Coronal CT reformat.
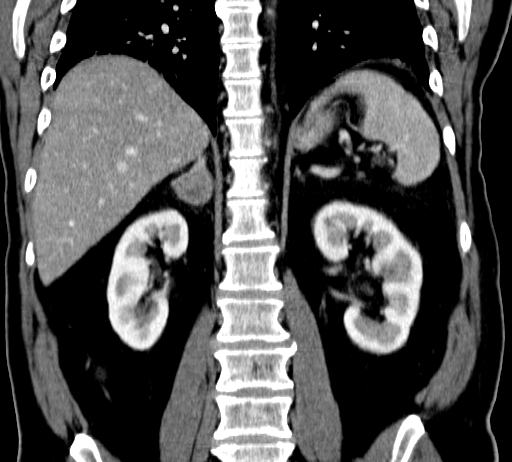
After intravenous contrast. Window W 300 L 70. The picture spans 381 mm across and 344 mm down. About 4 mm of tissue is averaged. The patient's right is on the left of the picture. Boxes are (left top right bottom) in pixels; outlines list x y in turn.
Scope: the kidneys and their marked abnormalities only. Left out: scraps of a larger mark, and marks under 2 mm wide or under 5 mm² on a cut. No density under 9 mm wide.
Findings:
Right kidney tissue: (105 208 190 352). Left kidney tissue: (311 200 425 357).
No focal abnormality is marked in either kidney on this image.